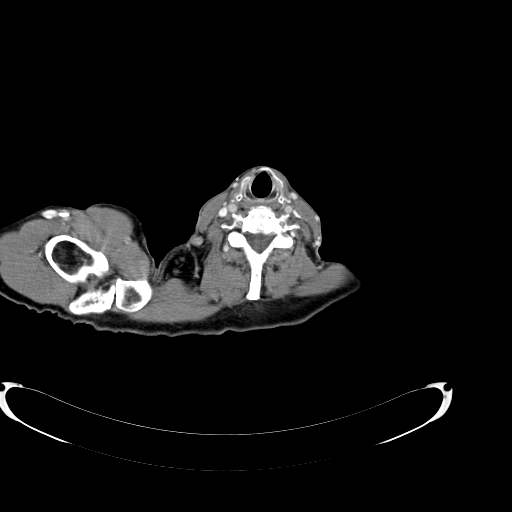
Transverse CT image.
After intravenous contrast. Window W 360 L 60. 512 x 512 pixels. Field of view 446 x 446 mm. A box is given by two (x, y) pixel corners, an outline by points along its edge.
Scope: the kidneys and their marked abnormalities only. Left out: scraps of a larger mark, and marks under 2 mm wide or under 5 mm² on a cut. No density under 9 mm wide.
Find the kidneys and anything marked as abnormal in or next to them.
This slice is roughly 32 cm above the level of the kidneys and shows no kidney.